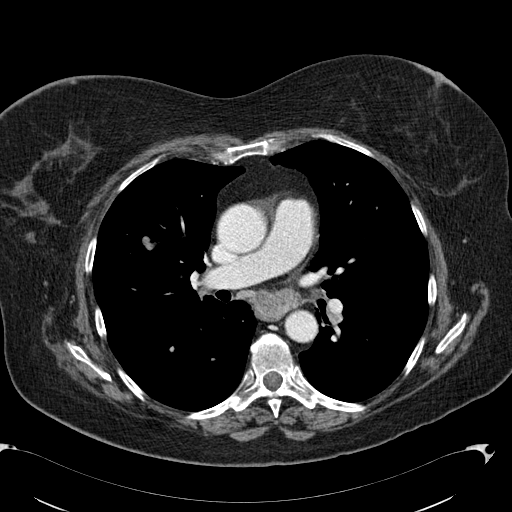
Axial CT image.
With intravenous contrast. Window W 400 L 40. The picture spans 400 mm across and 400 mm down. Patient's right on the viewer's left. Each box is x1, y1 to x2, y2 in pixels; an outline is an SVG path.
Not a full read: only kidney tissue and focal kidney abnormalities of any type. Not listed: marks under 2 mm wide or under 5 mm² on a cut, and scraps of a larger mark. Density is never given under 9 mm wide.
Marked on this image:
This slice is roughly 12 cm above the level of the kidneys and shows no kidney.